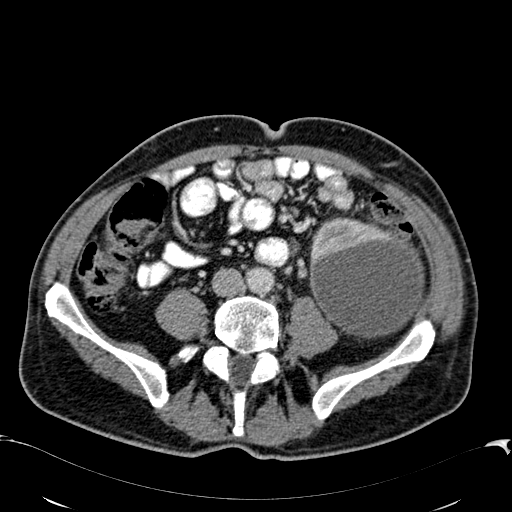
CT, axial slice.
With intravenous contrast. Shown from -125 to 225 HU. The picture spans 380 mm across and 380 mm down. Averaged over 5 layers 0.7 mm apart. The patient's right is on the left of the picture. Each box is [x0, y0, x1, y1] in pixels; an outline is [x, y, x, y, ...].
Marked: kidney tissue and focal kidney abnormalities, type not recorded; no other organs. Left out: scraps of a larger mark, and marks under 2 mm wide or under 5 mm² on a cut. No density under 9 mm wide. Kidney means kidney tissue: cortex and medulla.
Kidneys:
This cut lies at the very end of the right kidney. Left kidney tissue: outline [331, 220, 352, 221, 388, 236, 384, 239, 375, 239, 364, 243, 354, 244, 343, 249, 339, 249, 335, 252, 323, 254, 313, 258, 314, 239, 316, 233, 324, 224].
87 x 78 mm focal lesion of the left kidney, outline [384, 238, 395, 239, 406, 244, 421, 261, 424, 272, 424, 292, 420, 307, 405, 327, 395, 333, 386, 336, 370, 337, 343, 331, 334, 326, 330, 322, 315, 299, 310, 284, 310, 266, 312, 260, 319, 255, 334, 252, 338, 249, 342, 249, 353, 244]; attenuation near 20 HU, near water density, lower than the kidney tissue beside it (about 100 HU).